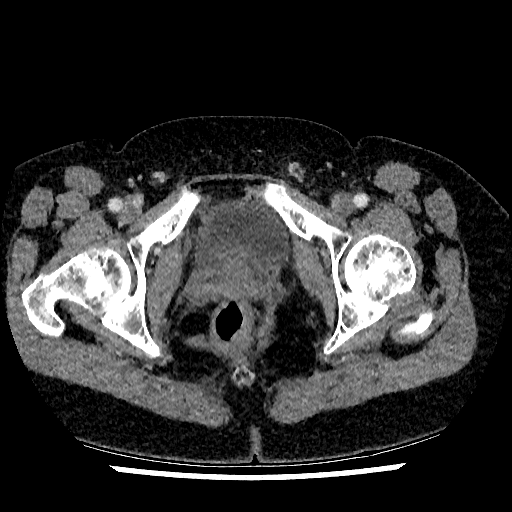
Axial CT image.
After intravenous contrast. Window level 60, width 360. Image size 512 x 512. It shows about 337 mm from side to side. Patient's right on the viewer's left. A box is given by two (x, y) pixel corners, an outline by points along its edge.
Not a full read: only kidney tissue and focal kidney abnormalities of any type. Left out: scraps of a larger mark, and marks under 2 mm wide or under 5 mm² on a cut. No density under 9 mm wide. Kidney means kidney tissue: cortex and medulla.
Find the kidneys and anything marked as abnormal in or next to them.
No kidney is on this slice, which lies about 18 cm below the level of the kidneys.